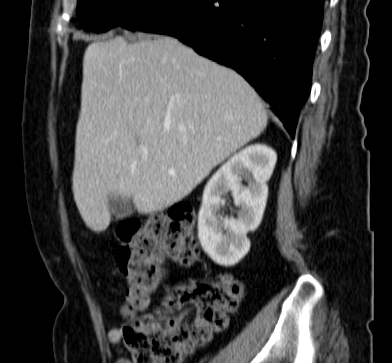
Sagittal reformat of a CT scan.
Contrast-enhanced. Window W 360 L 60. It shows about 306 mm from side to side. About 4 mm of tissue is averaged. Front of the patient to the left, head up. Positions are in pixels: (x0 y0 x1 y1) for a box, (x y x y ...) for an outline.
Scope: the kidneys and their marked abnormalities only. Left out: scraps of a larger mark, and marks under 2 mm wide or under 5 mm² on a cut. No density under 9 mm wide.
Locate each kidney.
The right renal parenchyma is at (196 141 279 269).
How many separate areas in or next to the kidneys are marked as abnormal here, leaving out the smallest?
One.
Right renal lesion, posterior part, at (247 229 256 235).